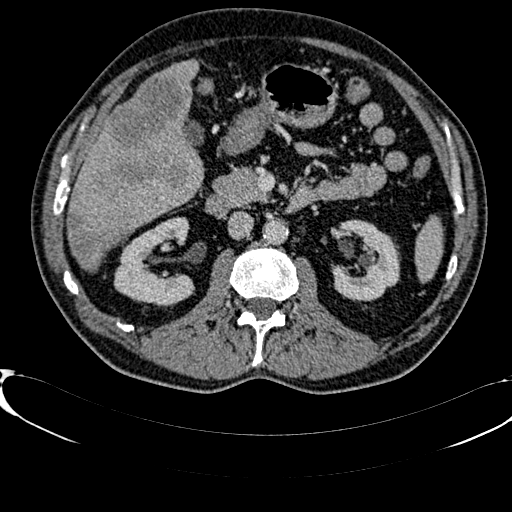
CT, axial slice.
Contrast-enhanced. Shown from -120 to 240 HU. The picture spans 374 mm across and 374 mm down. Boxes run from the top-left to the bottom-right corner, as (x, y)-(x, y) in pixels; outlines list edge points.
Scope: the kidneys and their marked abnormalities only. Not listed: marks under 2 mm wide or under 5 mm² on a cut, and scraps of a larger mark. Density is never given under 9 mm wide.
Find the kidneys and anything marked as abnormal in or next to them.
Right kidney (112, 216)-(195, 307). Left kidney tissue: outline (348, 220) (363, 220) (364, 222) (370, 223) (382, 233) (387, 235) (393, 241) (394, 247) (396, 248) (399, 266) (398, 281) (396, 285) (390, 287) (382, 297) (377, 298) (376, 300) (353, 300) (352, 298) (345, 297) (343, 294) (341, 294) (335, 289) (333, 266) (340, 267) (351, 277) (360, 278) (366, 276) (368, 268) (374, 266) (378, 262) (379, 258) (378, 254) (368, 249) (364, 245) (363, 239) (358, 235) (349, 231) (338, 230) (340, 228) (342, 223) (347, 222), cut through its interpolar region.
Marked area at the sinus of the left kidney, at (338, 240)-(345, 247); only its edge is cut here; like every area marked in the sinus, possibly part of the collecting system rather than a lesion. Area marked in the left renal sinus, at (358, 254)-(372, 268).
No focal abnormality is marked in the right kidney on this image.
Impression: two marked areas on this image.